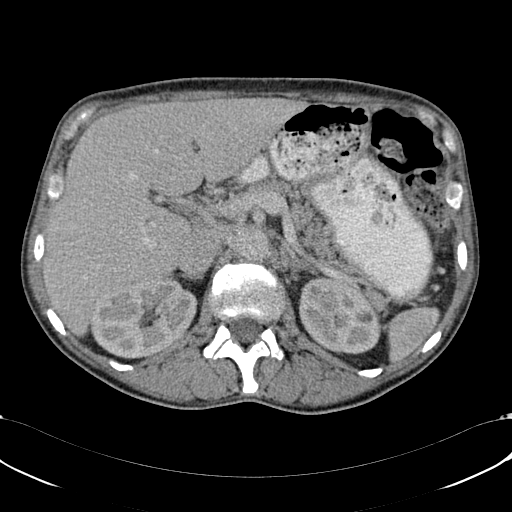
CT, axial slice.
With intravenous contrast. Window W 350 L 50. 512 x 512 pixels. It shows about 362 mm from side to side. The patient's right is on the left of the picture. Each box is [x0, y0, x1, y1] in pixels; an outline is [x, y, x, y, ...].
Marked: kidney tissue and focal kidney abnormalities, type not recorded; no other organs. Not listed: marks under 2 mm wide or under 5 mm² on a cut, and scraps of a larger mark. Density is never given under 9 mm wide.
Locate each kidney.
Right kidney [90, 278, 199, 360]. The left renal parenchyma is at [297, 276, 382, 355], cut through its upper pole.
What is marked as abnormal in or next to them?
- Lesion of the left kidney, lateral part, 10 x 7 mm, at [357, 312, 374, 323].
No focal abnormality is marked in the right kidney on this image.